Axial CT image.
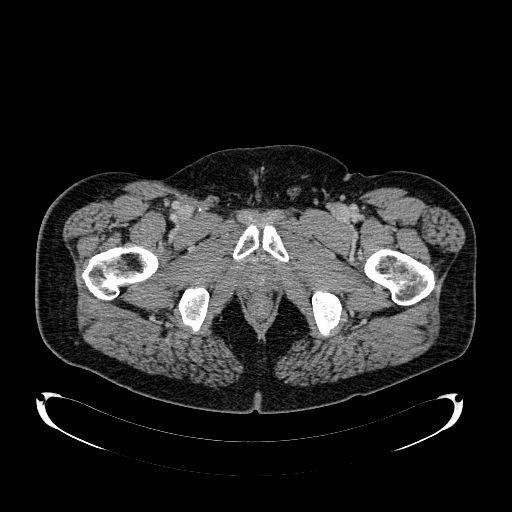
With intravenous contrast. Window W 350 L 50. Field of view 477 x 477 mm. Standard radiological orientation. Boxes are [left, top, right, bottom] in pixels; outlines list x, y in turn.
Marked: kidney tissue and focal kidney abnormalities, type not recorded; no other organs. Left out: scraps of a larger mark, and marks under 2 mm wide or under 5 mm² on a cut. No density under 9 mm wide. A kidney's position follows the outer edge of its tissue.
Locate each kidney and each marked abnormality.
This slice is roughly 24 cm below the level of the kidneys and shows no kidney.